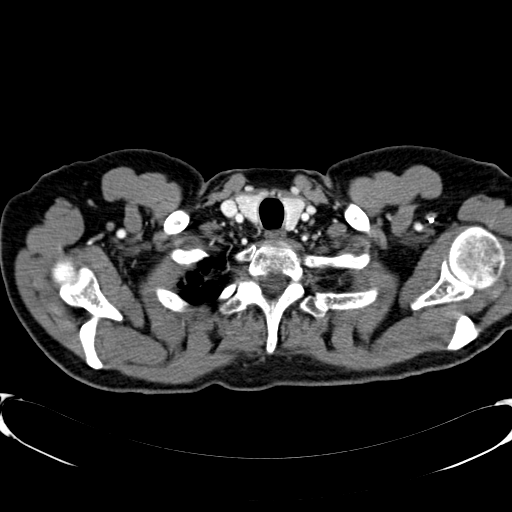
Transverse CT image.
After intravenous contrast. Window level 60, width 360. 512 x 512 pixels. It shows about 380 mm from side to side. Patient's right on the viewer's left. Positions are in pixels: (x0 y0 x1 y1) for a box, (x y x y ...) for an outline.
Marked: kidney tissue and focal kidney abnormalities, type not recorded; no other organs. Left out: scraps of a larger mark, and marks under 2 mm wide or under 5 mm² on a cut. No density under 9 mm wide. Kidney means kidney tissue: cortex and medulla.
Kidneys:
No kidney is on this slice, which lies roughly 30 cm above the level of the kidneys.